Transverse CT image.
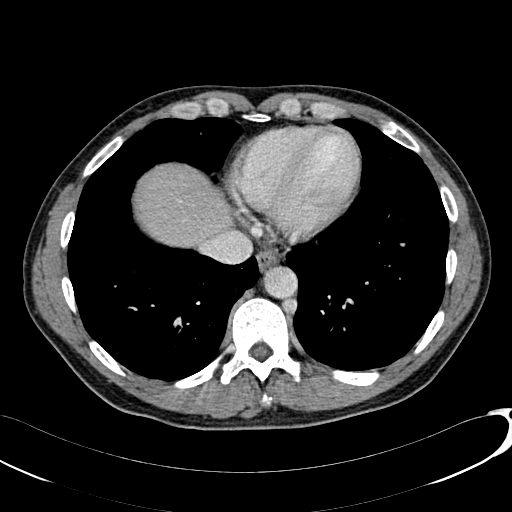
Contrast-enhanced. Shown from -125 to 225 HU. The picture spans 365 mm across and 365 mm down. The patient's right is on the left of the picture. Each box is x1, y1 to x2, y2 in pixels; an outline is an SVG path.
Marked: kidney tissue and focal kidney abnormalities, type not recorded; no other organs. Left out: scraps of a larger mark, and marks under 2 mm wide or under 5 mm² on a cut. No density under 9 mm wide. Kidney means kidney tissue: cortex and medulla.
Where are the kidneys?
No kidney is on this slice, which lies roughly 7 cm above the level of the kidneys.
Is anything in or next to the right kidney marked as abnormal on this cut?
No.
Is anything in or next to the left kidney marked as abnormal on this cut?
No.